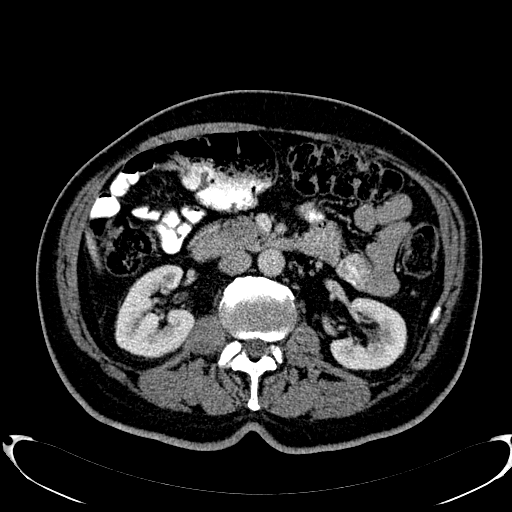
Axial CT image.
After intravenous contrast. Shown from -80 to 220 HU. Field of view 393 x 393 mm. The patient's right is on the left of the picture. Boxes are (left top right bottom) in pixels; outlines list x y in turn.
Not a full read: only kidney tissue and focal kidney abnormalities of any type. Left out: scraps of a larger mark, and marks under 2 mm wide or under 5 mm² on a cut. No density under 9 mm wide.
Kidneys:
Right kidney tissue: outline (167 264 172 264 173 266 181 268 183 275 180 283 175 289 167 290 161 288 153 293 150 297 150 307 147 310 150 313 155 314 159 318 158 326 161 330 167 325 169 314 173 310 189 311 194 319 193 328 190 331 189 336 186 338 186 340 180 347 175 350 172 350 171 352 166 353 164 356 138 356 137 354 130 352 129 350 121 348 117 343 116 322 117 317 119 316 120 307 124 303 130 288 142 276 148 274 155 268 166 266); the slice crosses its middle third. Left kidney tissue: outline (357 298 367 298 368 300 378 301 381 304 386 305 391 309 395 310 404 319 406 327 406 343 403 353 390 366 384 367 383 369 349 369 348 367 345 367 337 362 334 355 331 352 331 344 335 340 353 339 354 342 357 344 366 345 370 341 376 340 378 338 378 325 372 320 366 318 364 315 358 313 352 306 352 302), at the level of its middle third.
No focal abnormality is marked in either kidney on this image.